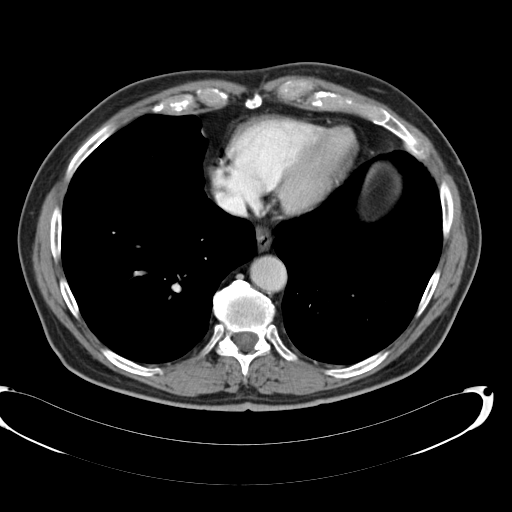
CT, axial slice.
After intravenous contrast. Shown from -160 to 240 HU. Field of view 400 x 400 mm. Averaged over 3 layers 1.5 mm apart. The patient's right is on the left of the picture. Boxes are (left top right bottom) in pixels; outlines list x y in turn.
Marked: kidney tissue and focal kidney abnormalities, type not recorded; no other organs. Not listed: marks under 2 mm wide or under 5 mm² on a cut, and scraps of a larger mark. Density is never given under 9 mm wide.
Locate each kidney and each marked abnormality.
No kidney is on this slice, which lies about 9 cm above the level of the kidney.